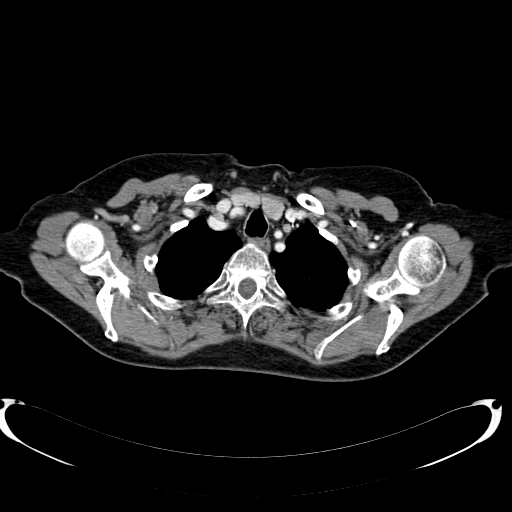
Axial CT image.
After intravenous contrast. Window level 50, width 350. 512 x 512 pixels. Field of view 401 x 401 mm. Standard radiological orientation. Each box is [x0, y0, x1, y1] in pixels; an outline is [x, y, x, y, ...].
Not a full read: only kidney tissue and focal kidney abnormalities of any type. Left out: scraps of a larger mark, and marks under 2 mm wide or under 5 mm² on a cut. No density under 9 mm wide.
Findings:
This slice is about 21 cm above the level of the kidneys and shows no kidney.